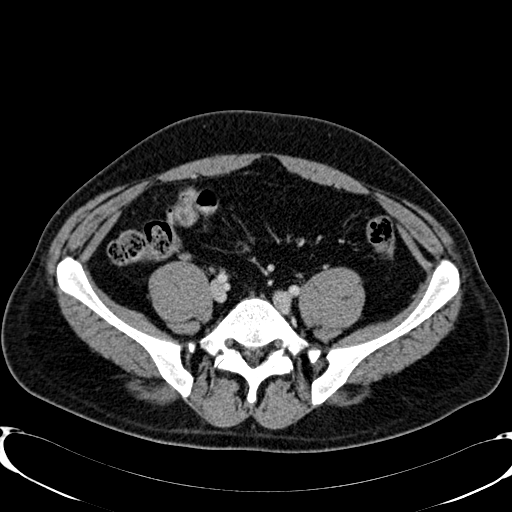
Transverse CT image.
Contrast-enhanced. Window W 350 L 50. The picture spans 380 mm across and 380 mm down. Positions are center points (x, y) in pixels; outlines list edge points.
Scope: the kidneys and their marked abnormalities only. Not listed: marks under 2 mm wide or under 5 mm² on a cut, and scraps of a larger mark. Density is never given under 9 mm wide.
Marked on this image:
This slice is roughly 10 cm below the level of the kidneys and shows no kidney.